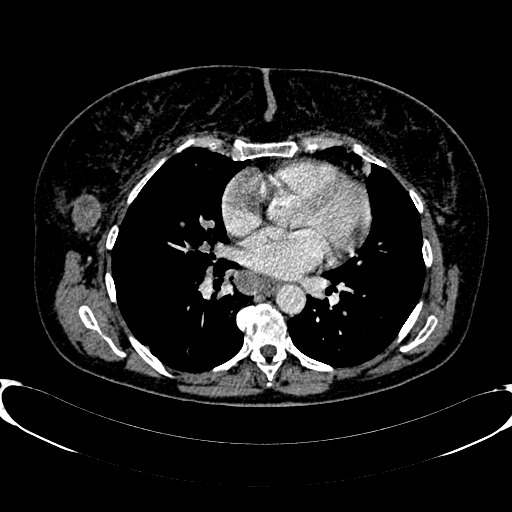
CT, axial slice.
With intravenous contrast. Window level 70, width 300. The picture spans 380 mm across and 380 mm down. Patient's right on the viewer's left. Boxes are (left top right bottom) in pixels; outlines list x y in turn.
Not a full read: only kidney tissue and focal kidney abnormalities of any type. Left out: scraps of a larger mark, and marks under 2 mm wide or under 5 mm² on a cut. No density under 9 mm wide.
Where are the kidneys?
The slice lies above the level of the kidneys, by roughly 9 cm; no kidney tissue is cut.
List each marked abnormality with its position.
None.